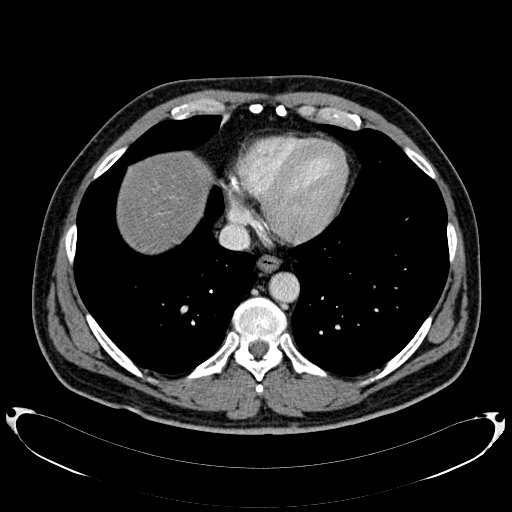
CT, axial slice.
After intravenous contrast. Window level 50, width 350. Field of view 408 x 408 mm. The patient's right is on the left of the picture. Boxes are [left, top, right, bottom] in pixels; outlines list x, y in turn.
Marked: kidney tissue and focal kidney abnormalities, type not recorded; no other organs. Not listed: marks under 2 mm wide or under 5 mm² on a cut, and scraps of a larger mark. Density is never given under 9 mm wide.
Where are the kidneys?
The slice lies above the level of the kidneys, by about 10 cm; no kidney tissue is cut.
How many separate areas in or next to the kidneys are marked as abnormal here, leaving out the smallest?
None.